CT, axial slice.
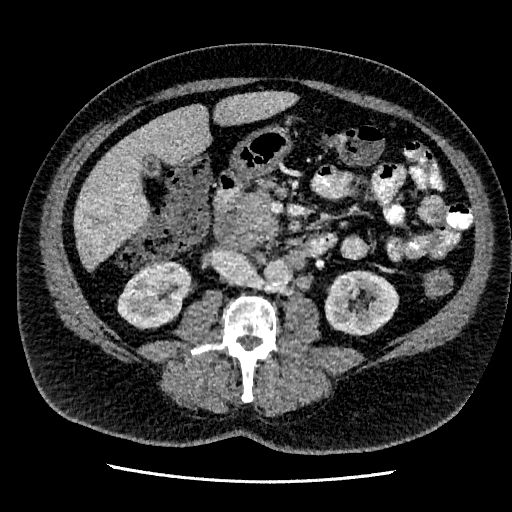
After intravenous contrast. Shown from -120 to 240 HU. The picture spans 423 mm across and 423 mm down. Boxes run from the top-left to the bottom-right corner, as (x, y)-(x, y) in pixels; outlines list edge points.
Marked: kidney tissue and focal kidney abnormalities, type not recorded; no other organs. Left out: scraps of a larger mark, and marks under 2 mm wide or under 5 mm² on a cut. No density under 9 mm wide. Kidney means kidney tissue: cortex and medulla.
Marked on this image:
Right kidney tissue: outline (159, 263) (176, 263) (184, 267) (188, 271) (190, 276) (190, 287) (188, 295) (183, 299) (180, 311) (177, 317) (174, 319) (156, 327) (135, 326) (121, 317) (118, 311) (118, 300) (126, 288) (128, 282) (134, 276) (149, 267) (158, 265). Left kidney tissue: outline (353, 271) (368, 271) (385, 278) (395, 287) (399, 295) (399, 305) (395, 315) (384, 327) (377, 330) (373, 334) (353, 335) (341, 332) (340, 330) (335, 329) (326, 317) (325, 304) (335, 281) (340, 276) (348, 274).
No focal abnormality is marked in either kidney on this image.